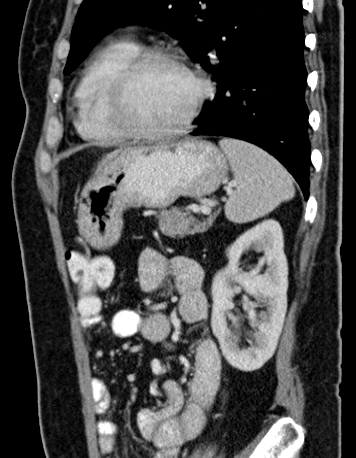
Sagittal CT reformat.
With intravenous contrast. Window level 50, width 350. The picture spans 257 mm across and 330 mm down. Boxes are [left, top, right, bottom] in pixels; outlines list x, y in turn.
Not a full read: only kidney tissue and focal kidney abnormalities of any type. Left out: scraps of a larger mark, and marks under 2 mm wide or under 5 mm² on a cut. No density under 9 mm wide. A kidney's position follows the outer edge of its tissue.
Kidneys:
Left kidney tissue: [209, 217, 291, 374].